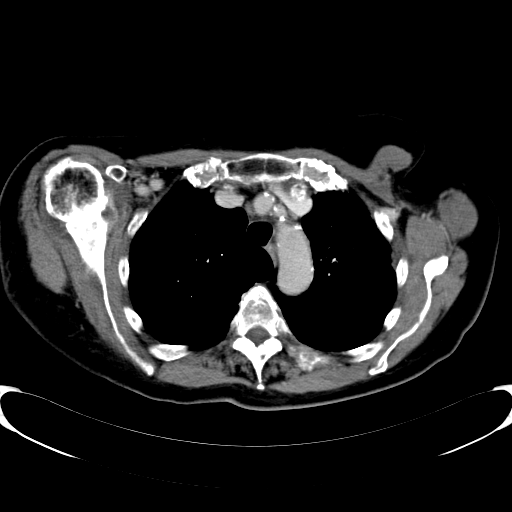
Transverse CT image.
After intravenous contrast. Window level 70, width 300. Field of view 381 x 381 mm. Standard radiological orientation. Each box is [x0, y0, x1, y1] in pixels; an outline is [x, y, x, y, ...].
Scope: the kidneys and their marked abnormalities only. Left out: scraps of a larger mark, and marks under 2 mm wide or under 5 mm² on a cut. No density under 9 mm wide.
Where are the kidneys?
No kidney is on this slice, which lies roughly 15 cm above the level of the kidneys.
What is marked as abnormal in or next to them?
None.